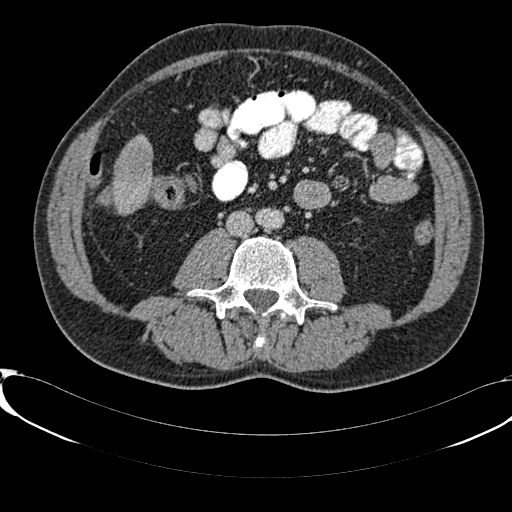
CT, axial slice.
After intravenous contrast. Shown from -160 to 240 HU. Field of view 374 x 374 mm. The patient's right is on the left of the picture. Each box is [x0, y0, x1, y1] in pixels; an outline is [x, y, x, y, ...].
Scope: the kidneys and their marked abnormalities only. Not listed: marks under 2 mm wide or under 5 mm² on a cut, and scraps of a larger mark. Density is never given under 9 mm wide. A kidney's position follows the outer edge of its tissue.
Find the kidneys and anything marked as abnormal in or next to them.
No kidney is on this slice, which lies less than 3 cm below the level of the kidneys.